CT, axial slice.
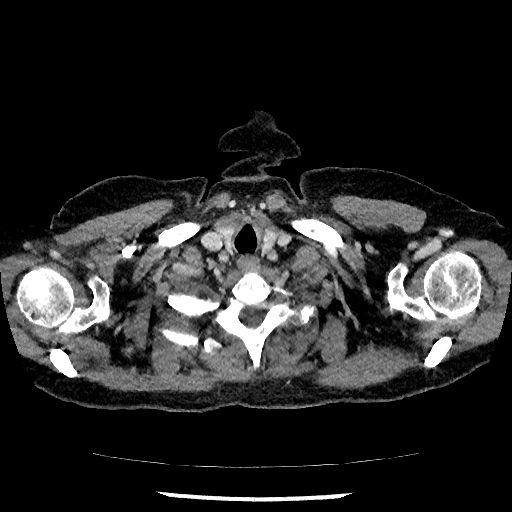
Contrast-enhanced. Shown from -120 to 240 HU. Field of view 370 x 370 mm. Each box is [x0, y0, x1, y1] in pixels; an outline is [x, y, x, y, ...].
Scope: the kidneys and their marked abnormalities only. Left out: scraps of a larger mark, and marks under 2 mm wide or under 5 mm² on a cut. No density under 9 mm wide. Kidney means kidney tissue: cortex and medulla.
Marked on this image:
This slice is about 27 cm above the level of the kidneys and shows no kidney.